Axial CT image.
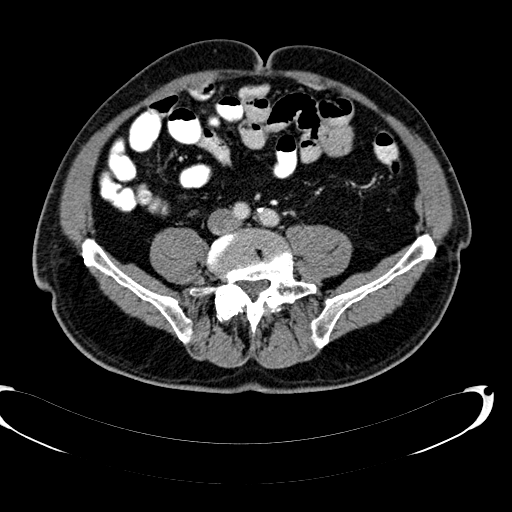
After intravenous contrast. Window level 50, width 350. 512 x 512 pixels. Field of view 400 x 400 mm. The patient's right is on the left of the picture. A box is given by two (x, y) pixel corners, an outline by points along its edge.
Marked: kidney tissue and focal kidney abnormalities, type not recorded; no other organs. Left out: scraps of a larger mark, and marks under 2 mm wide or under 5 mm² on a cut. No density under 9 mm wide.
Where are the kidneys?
No kidney is on this slice, which lies about 4 cm below the level of the kidney.
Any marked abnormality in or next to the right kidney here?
No.
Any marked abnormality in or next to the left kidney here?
No.